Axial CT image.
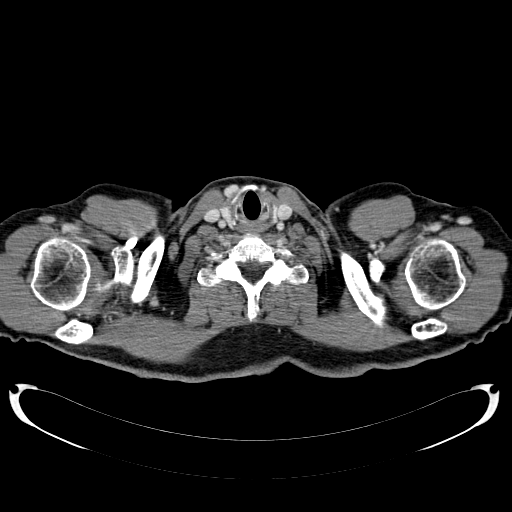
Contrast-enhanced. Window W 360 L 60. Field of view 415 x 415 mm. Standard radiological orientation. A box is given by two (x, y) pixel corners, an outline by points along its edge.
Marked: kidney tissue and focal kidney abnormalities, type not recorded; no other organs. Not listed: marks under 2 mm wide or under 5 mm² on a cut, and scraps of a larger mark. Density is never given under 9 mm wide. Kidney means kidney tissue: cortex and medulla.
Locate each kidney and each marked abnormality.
No kidney is on this slice, which lies about 26 cm above the level of the kidneys.